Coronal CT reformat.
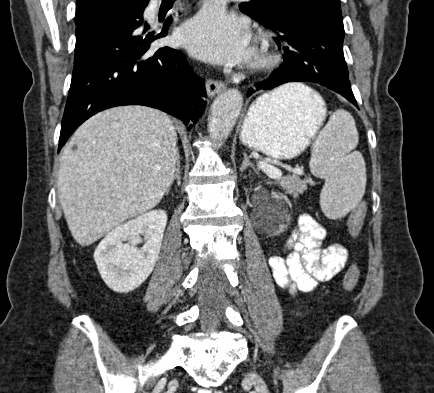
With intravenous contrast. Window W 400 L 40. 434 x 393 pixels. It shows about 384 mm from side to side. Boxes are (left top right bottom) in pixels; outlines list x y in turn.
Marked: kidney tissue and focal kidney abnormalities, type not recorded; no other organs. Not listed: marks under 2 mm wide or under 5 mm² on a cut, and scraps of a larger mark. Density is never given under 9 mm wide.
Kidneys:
The right renal parenchyma is at (92 207 169 294). Left kidney (279 192 293 207).
No lesion is recorded in either kidney on this cut.